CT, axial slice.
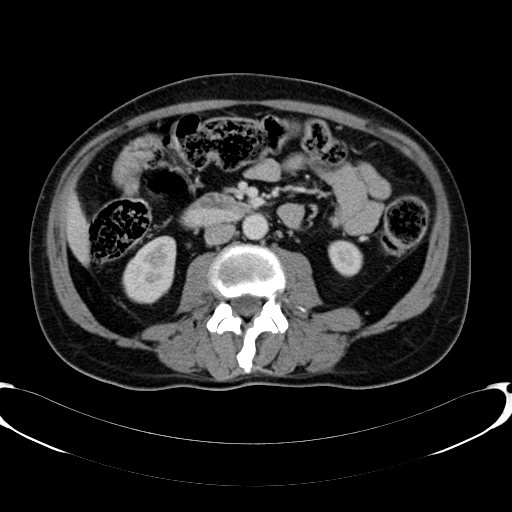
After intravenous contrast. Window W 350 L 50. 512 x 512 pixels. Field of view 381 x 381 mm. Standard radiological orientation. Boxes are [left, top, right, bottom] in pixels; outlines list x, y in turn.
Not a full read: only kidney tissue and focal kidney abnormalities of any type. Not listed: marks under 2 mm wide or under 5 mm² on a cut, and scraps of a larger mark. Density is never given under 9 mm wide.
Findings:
Right kidney tissue: [122, 234, 178, 306]; the slice crosses its lower pole. The left renal parenchyma is at [326, 239, 365, 279], cut through its lower pole.
No focal lesion is recorded in either kidney on this cut.